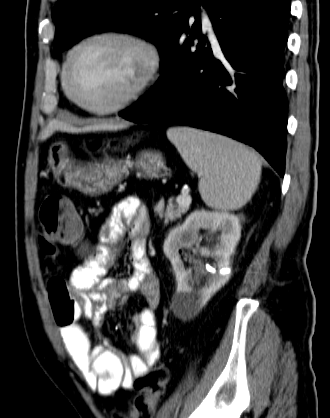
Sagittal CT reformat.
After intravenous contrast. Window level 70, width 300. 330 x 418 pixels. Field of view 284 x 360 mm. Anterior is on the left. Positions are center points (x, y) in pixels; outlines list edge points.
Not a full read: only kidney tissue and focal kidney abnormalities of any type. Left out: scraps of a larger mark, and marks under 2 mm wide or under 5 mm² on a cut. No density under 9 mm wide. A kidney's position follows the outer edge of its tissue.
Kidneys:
Left kidney tissue: outline (197, 210) (225, 211) (237, 215) (243, 215) (245, 218) (241, 227) (241, 240) (232, 259) (233, 276) (230, 281) (211, 298) (209, 303) (203, 310) (200, 309) (200, 305) (203, 301) (197, 294) (186, 291) (180, 291) (175, 293) (175, 279) (172, 268) (163, 249) (163, 243) (168, 234) (168, 230) (171, 230) (181, 223) (191, 212).
[{"finding": "focal lesion", "kidney": "left", "site": "anterior lower third", "size": "29 by 27 mm", "density": "mean about 20 HU, near water density", "location": "center (186, 306)"},
{"finding": "focal lesion", "kidney": "left", "notes": "only its edge is cut here", "location": "center (188, 235)"}]